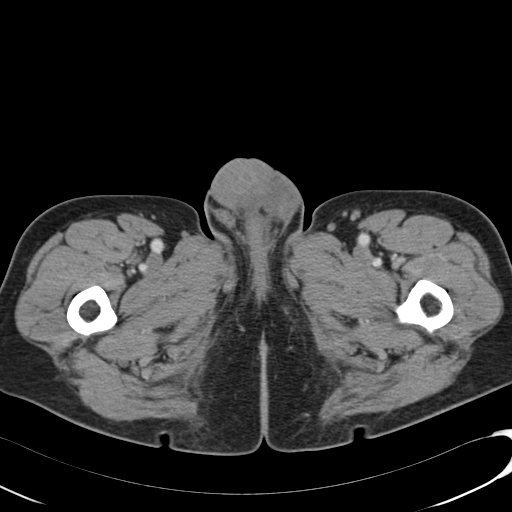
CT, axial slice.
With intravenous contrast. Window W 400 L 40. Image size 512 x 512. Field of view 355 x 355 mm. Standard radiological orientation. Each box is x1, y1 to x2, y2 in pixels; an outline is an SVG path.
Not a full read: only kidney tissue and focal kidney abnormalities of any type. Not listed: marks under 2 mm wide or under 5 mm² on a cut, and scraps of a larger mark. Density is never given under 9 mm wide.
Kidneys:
No kidney is on this slice, which lies about 24 cm below the level of the kidneys.